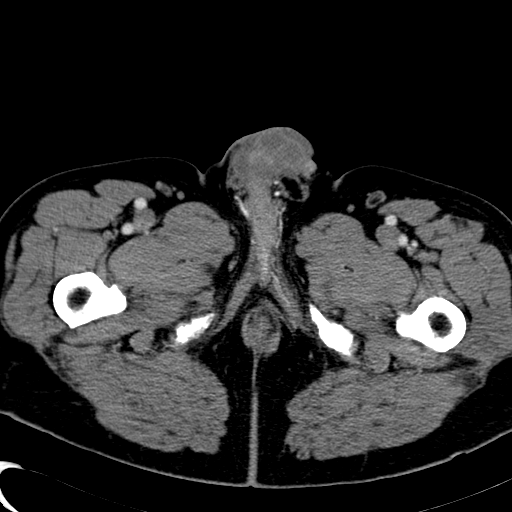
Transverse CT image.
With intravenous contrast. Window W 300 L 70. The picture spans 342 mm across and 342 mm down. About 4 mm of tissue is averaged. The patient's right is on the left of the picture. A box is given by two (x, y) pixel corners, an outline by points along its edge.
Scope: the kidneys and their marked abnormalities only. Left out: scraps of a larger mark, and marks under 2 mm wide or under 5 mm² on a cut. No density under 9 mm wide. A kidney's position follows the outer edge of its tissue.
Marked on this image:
This slice is about 22 cm below the level of the kidneys and shows no kidney.